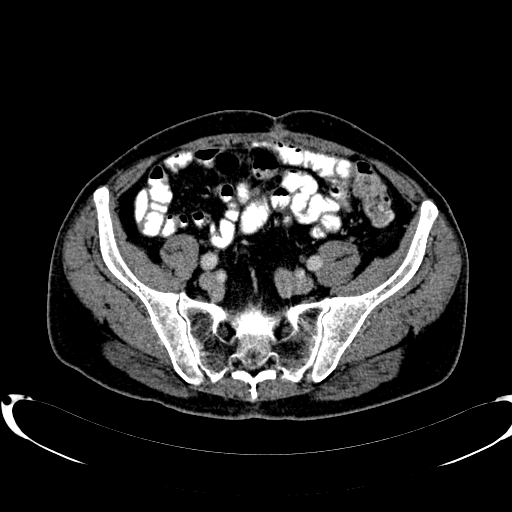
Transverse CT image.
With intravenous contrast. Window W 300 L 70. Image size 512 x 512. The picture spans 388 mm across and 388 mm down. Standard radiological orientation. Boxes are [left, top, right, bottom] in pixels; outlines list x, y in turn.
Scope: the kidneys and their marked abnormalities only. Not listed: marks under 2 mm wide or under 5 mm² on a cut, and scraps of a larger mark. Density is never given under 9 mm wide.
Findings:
This slice is roughly 7 cm below the level of the kidneys and shows no kidney.